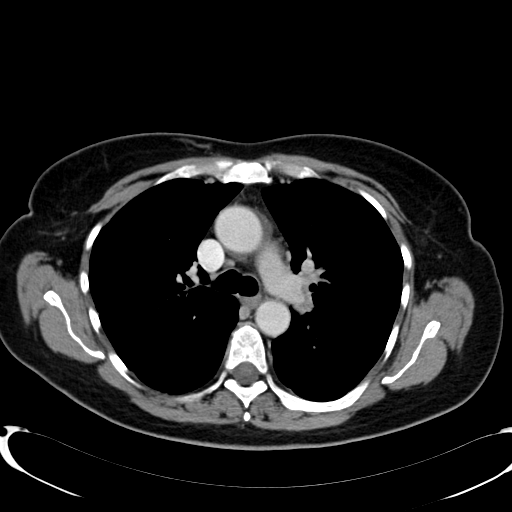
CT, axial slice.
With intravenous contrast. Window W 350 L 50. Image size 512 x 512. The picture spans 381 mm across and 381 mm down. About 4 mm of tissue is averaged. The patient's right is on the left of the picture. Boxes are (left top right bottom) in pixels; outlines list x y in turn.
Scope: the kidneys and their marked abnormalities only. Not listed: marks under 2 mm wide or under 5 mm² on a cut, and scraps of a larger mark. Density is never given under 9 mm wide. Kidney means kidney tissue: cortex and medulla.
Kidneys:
No kidney is on this slice, which lies about 16 cm above the level of the kidneys.